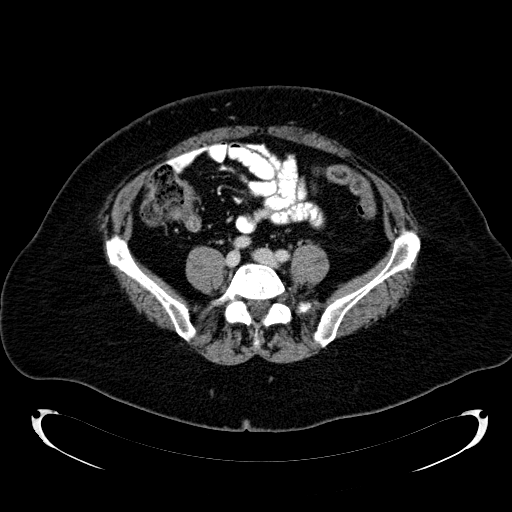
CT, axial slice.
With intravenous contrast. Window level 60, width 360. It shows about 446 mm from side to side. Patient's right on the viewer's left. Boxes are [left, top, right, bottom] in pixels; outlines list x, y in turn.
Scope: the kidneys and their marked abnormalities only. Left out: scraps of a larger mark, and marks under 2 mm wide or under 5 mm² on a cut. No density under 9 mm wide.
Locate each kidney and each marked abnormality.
The slice lies below the level of the kidneys, by roughly 4 cm; no kidney tissue is cut.